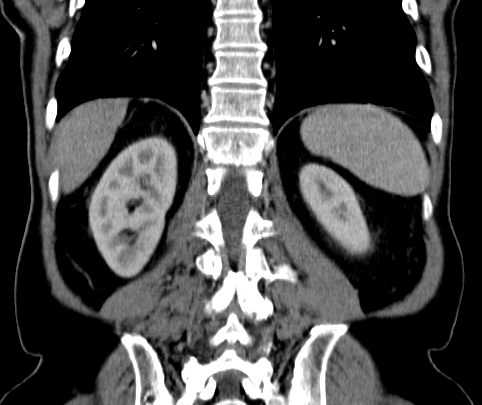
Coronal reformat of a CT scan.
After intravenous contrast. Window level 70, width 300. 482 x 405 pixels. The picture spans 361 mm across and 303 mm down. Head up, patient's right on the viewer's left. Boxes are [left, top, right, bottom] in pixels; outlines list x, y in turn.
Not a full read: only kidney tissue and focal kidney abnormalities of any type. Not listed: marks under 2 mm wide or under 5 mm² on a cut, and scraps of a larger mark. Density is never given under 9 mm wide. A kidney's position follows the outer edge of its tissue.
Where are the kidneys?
Right kidney tissue: outline [150, 136, 164, 137, 174, 149, 177, 160, 177, 181, 175, 184, 175, 191, 172, 203, 168, 209, 168, 212, 165, 214, 165, 224, 163, 231, 155, 249, 143, 270, 134, 277, 125, 278, 118, 276, 110, 268, 98, 249, 97, 243, 90, 226, 90, 204, 95, 189, 101, 178, 119, 154, 138, 140]. Left kidney tissue: outline [311, 163, 329, 167, 346, 180, 351, 187, 362, 213, 367, 221, 368, 234, 370, 237, 366, 250, 351, 251, 348, 249, 326, 229, 311, 210, 300, 184, 302, 167].
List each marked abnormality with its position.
No focal abnormality is marked in either kidney on this image.